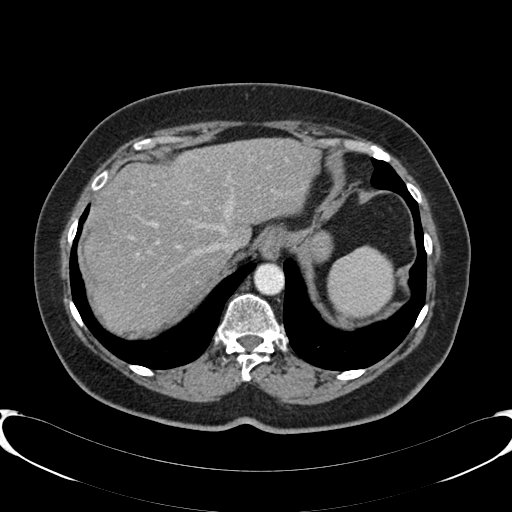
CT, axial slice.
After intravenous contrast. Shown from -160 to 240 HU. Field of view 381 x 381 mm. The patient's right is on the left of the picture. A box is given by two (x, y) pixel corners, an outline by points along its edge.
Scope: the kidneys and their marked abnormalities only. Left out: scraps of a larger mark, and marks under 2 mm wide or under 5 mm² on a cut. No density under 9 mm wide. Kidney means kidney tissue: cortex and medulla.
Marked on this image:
The slice lies above the level of the kidneys, by about 4 cm; no kidney tissue is cut.